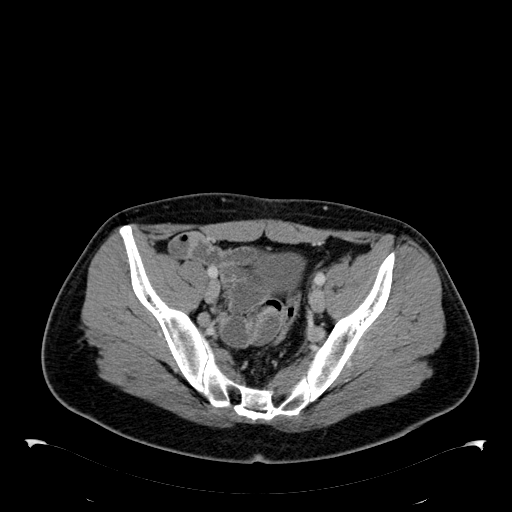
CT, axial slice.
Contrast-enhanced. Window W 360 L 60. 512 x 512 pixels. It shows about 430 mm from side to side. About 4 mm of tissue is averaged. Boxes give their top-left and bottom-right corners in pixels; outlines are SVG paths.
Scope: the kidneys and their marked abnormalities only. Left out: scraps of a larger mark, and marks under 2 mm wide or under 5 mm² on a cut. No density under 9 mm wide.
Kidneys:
The slice lies below the level of the kidneys, by roughly 14 cm; no kidney tissue is cut.